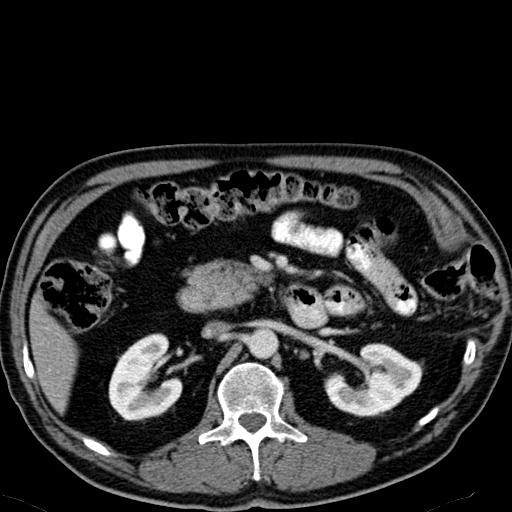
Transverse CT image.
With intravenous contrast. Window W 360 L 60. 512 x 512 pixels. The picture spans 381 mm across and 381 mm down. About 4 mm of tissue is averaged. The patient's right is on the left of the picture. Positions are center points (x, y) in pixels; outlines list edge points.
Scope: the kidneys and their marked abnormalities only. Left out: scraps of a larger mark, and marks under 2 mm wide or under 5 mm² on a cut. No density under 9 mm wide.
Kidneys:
Right kidney tissue: outline (152, 335) (161, 335) (167, 337) (168, 348) (167, 352) (153, 365) (151, 375) (145, 381) (144, 390) (154, 391) (161, 384) (172, 379) (180, 380) (183, 384) (183, 391) (181, 392) (179, 399) (164, 413) (159, 415) (153, 415) (152, 417) (137, 419) (136, 421) (128, 421) (114, 409) (112, 404) (111, 405) (109, 396) (110, 380) (114, 370) (116, 369) (118, 361) (120, 360) (122, 355) (138, 341), at the level of its interpolar region. Left kidney tissue: outline (368, 344) (384, 344) (388, 347) (395, 349) (397, 352) (399, 352) (407, 359) (417, 363) (421, 367) (422, 376) (419, 386) (410, 395) (405, 396) (391, 410) (385, 411) (384, 413) (378, 415) (365, 415) (364, 417) (362, 415) (348, 413) (347, 411) (340, 410) (338, 407) (336, 407) (329, 399) (327, 391) (325, 390) (325, 382) (327, 381) (329, 376) (337, 374) (343, 376) (344, 381) (354, 390) (366, 390) (368, 387) (368, 380) (370, 379) (374, 371) (382, 372) (384, 370) (384, 369) (381, 366) (371, 366) (367, 361) (361, 357) (361, 348) (365, 347), at the level of its interpolar region.
The left kidney shows no marked focal abnormality here.